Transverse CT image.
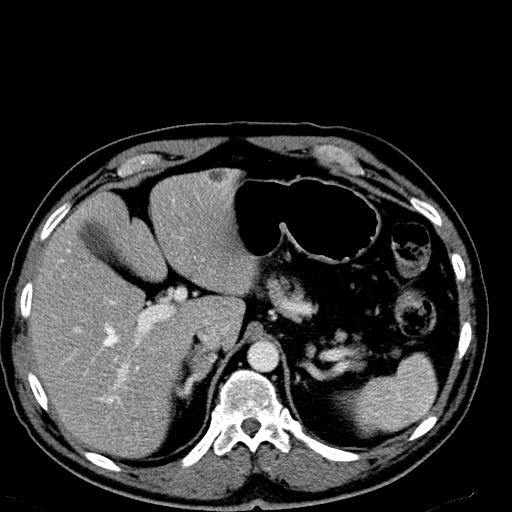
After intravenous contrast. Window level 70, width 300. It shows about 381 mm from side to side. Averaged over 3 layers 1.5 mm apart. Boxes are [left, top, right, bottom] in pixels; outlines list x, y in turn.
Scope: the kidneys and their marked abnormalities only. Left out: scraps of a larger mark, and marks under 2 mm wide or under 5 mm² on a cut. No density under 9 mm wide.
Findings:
The slice lies above the level of the kidneys, by less than 3 cm; no kidney tissue is cut.